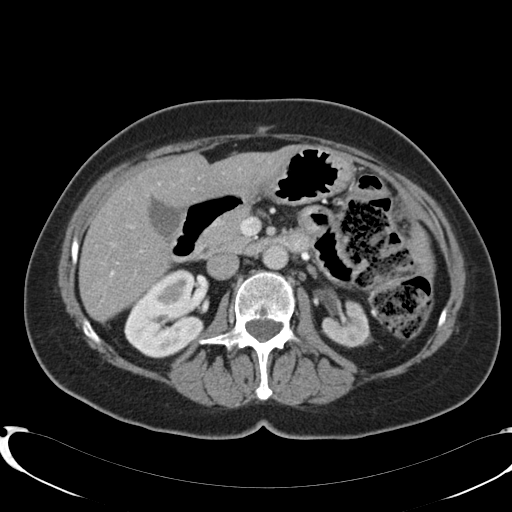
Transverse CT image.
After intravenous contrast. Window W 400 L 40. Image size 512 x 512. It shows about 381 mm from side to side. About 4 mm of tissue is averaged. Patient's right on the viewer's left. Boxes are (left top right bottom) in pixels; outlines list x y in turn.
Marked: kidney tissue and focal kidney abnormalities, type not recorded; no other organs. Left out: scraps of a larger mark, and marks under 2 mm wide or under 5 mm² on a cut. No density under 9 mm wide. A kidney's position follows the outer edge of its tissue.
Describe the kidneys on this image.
Right kidney (123 269 205 358), at the level of its interpolar region. Left kidney tissue: (321 299 372 349).
No lesion is recorded in either kidney on this cut.